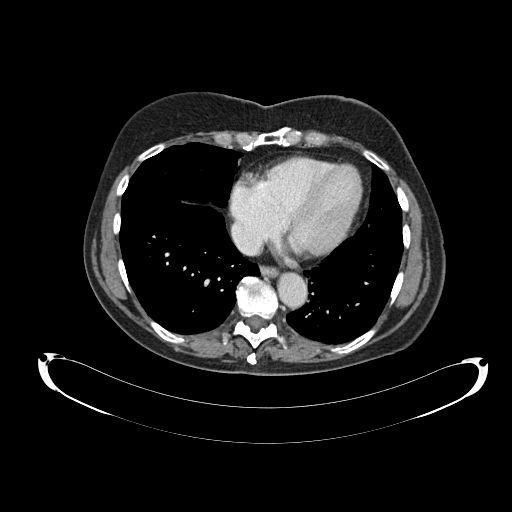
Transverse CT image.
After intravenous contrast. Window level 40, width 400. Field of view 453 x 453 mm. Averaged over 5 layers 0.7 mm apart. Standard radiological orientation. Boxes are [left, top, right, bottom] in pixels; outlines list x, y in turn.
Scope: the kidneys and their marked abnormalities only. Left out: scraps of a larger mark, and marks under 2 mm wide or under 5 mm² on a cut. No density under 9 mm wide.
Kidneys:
The slice lies above the level of the kidneys, by about 8 cm; no kidney tissue is cut.